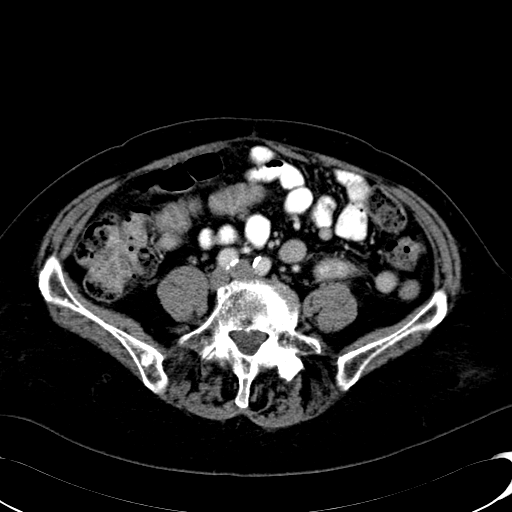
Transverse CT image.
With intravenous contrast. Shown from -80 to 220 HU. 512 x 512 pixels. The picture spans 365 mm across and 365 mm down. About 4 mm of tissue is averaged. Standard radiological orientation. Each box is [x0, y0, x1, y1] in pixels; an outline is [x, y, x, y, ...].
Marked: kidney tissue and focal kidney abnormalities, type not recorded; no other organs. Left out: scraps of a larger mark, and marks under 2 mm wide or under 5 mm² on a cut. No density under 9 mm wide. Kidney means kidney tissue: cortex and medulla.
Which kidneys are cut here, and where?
The slice lies below the level of the kidneys, by less than 3 cm; no kidney tissue is cut.
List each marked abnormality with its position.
None.